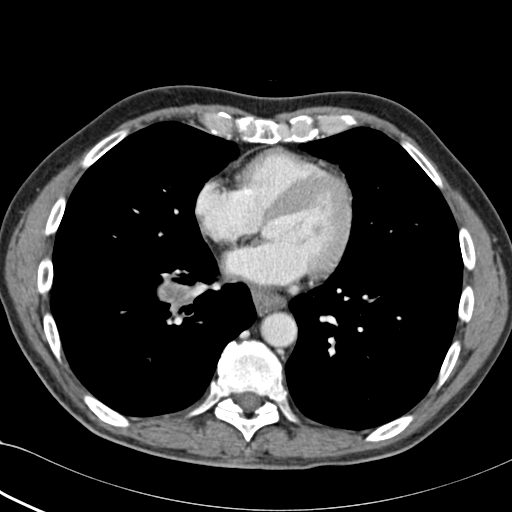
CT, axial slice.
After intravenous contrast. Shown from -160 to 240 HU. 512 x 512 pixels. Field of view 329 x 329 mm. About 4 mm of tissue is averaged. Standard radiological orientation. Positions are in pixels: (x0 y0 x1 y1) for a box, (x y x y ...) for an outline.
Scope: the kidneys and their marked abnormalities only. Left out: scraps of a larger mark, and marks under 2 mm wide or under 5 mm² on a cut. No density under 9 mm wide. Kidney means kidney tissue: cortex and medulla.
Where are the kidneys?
This slice is roughly 9 cm above the level of the kidney and shows no kidney.
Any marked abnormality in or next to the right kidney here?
No.
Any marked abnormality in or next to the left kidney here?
No.